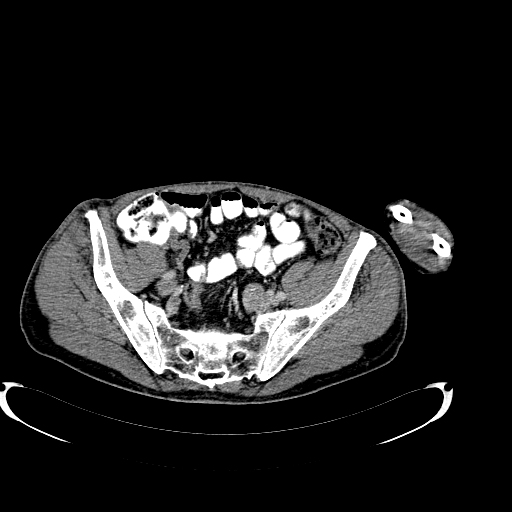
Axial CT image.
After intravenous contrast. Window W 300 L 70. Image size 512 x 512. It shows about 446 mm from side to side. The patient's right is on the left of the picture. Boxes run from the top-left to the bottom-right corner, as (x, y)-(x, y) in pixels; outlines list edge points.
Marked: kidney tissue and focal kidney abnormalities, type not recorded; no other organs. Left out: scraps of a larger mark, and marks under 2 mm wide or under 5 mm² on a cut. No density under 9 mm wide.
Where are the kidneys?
This slice is roughly 9 cm below the level of the kidneys and shows no kidney.
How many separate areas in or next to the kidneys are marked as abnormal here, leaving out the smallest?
None.